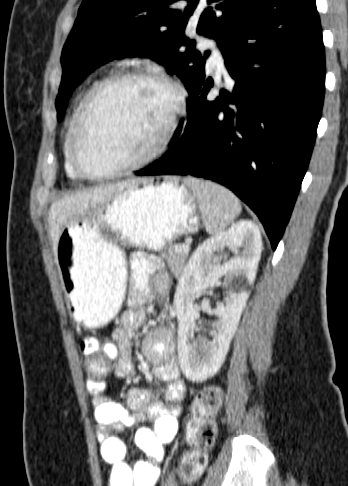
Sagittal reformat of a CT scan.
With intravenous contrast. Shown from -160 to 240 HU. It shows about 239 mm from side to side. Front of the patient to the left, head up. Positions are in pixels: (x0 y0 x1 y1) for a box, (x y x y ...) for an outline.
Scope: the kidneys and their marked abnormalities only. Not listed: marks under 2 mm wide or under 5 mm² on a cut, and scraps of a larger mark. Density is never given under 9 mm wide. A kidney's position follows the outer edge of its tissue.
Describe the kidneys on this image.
Left kidney tissue: outline (241 219 251 219 261 233 263 249 256 270 255 280 251 285 245 274 239 274 237 276 233 276 227 284 229 289 236 293 245 293 248 291 248 300 241 312 240 319 238 321 237 328 235 330 232 341 229 345 224 363 215 374 215 376 212 376 207 381 204 381 202 383 194 383 184 376 178 365 178 320 177 314 174 309 174 295 177 282 196 249 204 241 211 236 221 234 229 230).
[{"finding": "abnormality", "kidney": "left", "site": "posterior part", "size": "17 x 14 mm", "density": "attenuation near 10 HU, lower than the kidney tissue beside it (about 145 HU)", "location": "(226 273 253 294)"}]